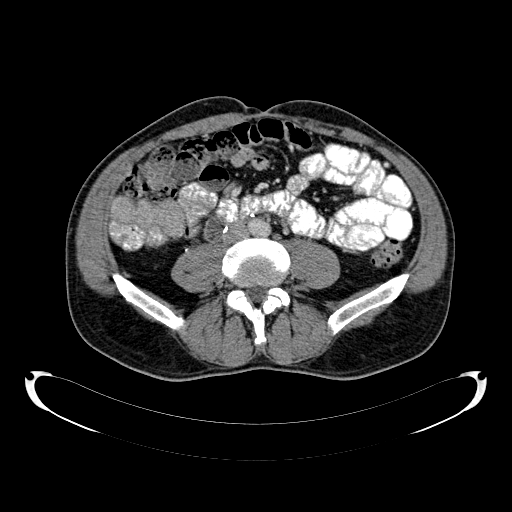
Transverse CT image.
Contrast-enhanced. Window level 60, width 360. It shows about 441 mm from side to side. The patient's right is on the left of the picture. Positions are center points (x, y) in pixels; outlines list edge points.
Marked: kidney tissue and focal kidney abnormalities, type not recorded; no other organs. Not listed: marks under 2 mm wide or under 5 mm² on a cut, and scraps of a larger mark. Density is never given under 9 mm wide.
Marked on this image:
The slice lies below the level of the kidneys, by less than 3 cm; no kidney tissue is cut.